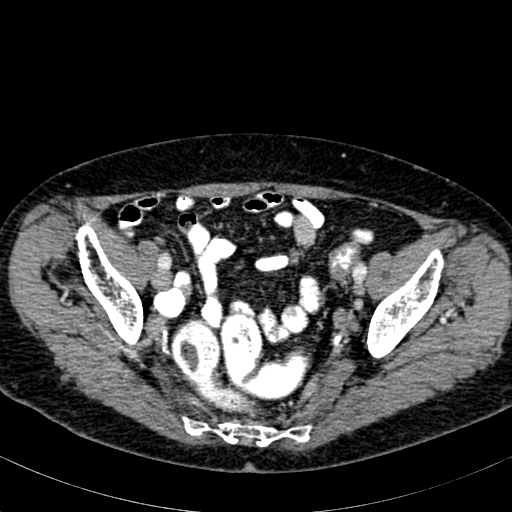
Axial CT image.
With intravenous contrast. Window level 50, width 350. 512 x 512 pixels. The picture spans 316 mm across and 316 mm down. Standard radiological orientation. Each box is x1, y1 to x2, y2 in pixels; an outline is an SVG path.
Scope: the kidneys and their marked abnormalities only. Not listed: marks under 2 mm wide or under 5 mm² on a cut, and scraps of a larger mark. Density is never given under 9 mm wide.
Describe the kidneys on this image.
No kidney is on this slice, which lies roughly 12 cm below the level of the kidneys.